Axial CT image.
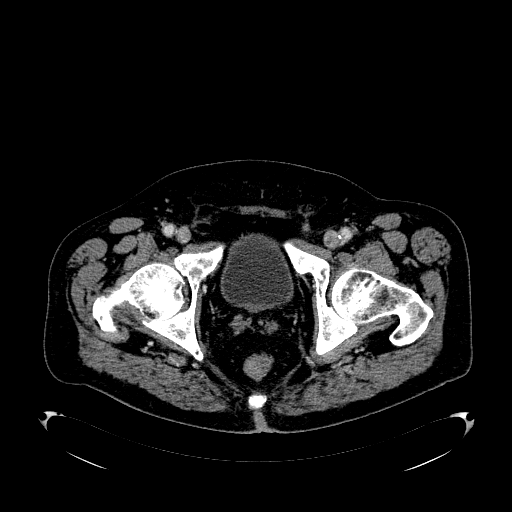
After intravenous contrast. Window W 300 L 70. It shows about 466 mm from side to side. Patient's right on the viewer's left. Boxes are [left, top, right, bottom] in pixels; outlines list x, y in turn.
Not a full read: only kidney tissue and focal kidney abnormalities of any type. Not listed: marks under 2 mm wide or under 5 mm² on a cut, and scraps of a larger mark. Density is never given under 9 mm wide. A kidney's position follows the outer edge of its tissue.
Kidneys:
This slice is about 21 cm below the level of the kidneys and shows no kidney.